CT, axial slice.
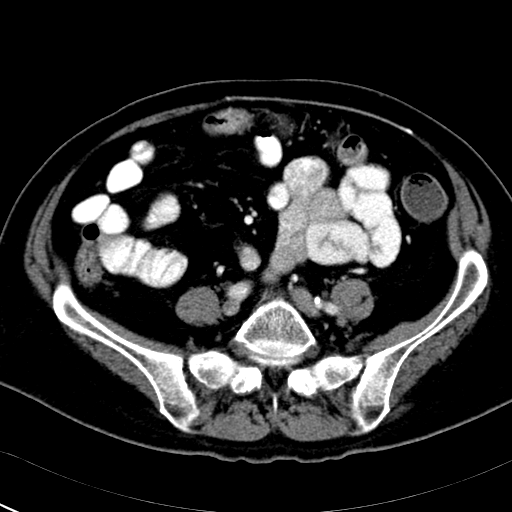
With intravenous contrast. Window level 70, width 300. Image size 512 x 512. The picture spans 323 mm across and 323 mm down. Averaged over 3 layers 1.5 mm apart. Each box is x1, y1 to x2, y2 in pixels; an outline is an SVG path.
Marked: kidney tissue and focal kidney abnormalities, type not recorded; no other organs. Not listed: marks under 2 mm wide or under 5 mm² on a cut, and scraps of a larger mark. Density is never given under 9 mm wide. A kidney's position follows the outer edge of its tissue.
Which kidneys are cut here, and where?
The slice lies below the level of the kidneys, by roughly 5 cm; no kidney tissue is cut.
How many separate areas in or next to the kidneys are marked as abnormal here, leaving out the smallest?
None.